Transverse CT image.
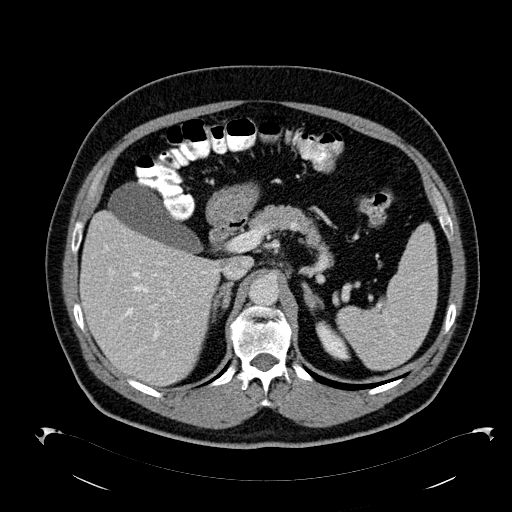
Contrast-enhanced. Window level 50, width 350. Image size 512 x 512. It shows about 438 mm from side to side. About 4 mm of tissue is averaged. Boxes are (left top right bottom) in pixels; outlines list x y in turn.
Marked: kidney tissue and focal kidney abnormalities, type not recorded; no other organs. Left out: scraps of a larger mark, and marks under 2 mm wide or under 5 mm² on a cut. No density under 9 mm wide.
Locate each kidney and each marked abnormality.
No right kidney on this image. Left kidney tissue: outline (319 323 323 323 328 326 335 334 340 338 342 338 349 353 348 359 336 358 324 348 316 330 316 327); the slice crosses its upper third.
No focal abnormality is marked in the left kidney on this image.